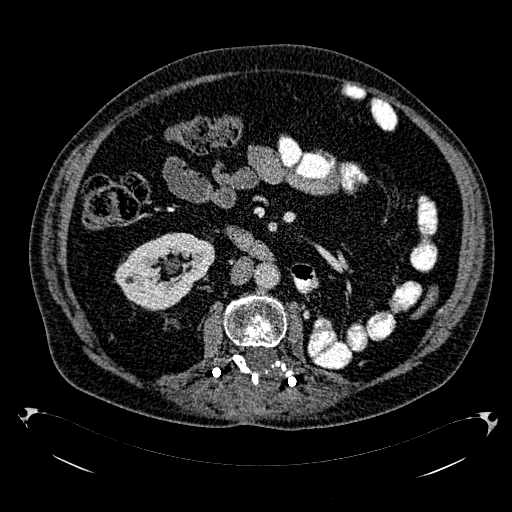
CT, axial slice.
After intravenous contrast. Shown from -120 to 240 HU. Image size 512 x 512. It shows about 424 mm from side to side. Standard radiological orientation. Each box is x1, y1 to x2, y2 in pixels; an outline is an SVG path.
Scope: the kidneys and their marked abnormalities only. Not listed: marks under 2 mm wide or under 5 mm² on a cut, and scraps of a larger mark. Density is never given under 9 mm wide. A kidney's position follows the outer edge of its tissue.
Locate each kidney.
Right kidney tissue: x1=114 y1=231 x2=217 y2=312. The left renal fossa holds no kidney.
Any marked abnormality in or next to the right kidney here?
Yes. Focal lesion of the right kidney, lateral part, 0.8 x 0.7 cm, at x1=124 y1=275 x2=135 y2=285.
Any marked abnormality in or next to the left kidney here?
No.